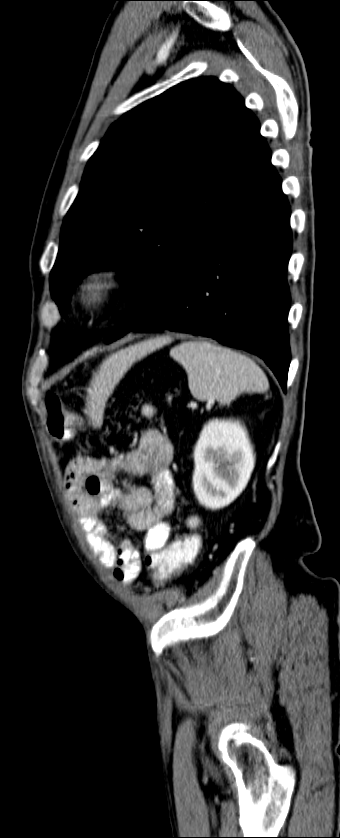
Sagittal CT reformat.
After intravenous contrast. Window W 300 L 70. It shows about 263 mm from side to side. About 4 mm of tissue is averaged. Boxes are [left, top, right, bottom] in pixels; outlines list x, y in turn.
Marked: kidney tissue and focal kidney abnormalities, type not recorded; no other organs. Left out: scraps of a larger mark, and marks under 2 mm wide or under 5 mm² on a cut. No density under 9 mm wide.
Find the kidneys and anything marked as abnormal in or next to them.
Left kidney tissue: [191, 418, 257, 512].
No focal abnormality is marked in the left kidney on this image.